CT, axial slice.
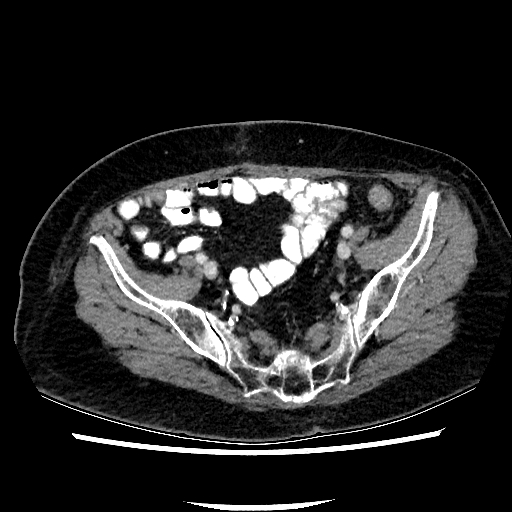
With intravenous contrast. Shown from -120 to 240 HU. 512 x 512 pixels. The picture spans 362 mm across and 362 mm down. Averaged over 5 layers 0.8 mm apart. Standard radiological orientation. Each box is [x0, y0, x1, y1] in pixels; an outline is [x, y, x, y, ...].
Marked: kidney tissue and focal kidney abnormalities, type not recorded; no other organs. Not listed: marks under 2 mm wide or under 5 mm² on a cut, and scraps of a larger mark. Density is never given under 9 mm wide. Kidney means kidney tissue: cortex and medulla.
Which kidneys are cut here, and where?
No kidney is on this slice, which lies about 9 cm below the level of the kidneys.
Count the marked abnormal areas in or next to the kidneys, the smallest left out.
None.